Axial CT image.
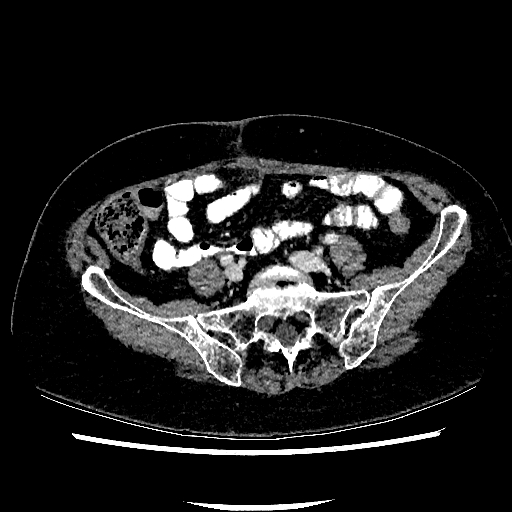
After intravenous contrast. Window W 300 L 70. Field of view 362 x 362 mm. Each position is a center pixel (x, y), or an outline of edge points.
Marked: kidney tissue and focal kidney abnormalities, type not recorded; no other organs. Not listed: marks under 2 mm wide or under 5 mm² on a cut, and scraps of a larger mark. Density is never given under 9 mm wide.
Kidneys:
No kidney is on this slice, which lies about 5 cm below the level of the kidneys.